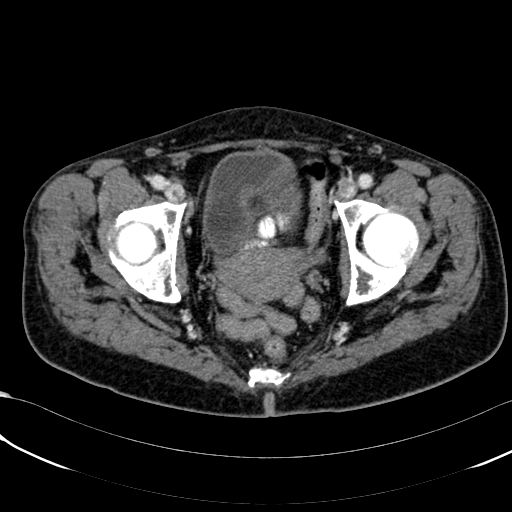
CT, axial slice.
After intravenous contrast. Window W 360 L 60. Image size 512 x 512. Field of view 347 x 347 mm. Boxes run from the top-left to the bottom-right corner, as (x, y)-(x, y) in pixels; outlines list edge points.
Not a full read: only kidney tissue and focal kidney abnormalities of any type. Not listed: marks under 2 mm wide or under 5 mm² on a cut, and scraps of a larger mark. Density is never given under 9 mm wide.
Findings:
This slice is about 13 cm below the level of the kidneys and shows no kidney.